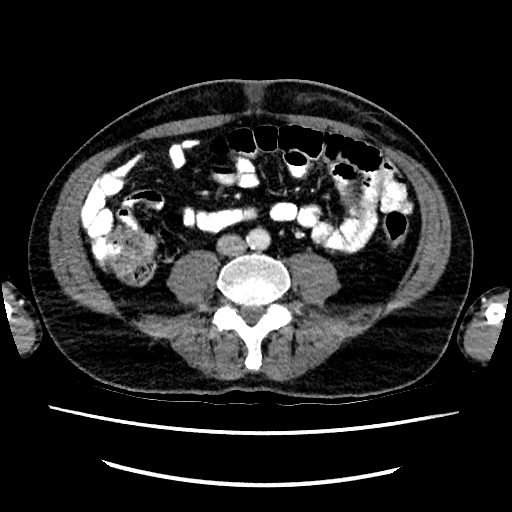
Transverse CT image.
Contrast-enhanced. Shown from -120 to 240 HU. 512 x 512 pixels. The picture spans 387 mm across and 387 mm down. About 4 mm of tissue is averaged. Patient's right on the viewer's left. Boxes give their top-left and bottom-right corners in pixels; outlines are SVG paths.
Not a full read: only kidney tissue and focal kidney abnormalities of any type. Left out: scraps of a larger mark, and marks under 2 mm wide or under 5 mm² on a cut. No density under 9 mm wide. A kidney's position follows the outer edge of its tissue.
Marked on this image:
This slice is about 3 cm below the level of the kidney and shows no kidney.